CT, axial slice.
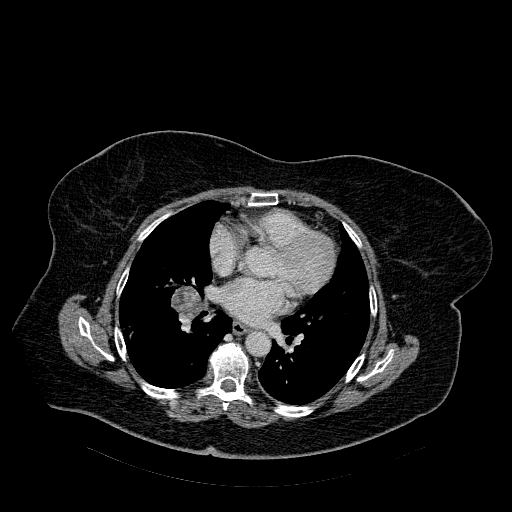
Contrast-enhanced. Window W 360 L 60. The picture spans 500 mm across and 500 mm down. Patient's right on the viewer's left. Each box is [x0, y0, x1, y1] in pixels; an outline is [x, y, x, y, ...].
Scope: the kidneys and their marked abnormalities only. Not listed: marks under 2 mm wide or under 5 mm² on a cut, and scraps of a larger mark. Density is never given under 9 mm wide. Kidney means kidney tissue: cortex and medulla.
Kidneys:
The slice lies above the level of the kidneys, by roughly 12 cm; no kidney tissue is cut.